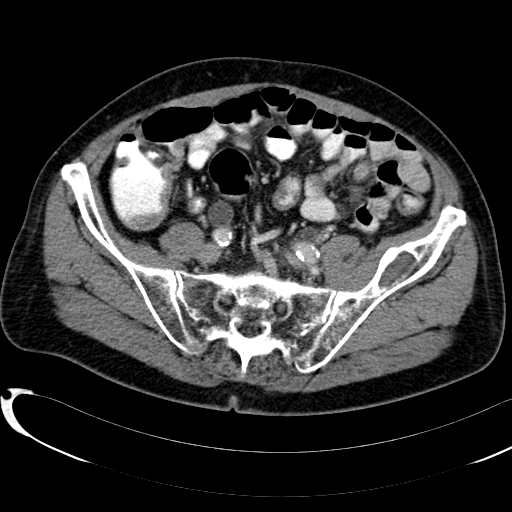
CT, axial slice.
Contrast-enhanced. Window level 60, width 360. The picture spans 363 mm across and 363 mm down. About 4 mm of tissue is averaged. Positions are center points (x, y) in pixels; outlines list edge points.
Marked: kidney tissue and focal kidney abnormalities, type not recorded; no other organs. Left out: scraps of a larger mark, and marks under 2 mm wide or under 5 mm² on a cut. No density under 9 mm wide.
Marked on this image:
This slice is roughly 4 cm below the level of the kidneys and shows no kidney.